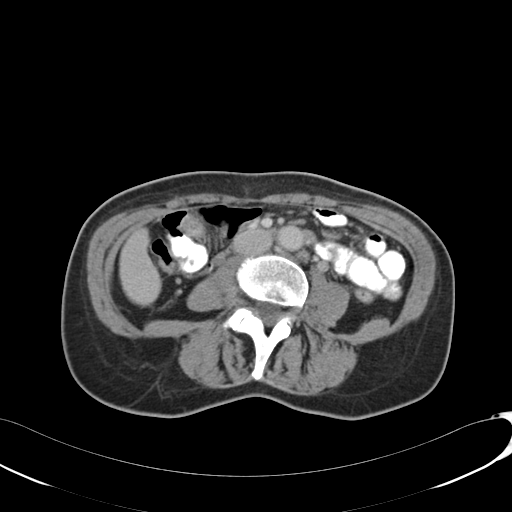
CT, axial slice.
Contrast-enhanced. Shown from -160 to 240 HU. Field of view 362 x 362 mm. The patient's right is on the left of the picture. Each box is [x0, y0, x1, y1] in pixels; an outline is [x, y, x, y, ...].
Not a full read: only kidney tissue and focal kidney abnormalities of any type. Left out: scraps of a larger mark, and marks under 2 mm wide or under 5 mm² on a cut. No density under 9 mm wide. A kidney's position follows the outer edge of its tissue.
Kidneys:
This slice is less than 3 cm below the level of the kidneys and shows no kidney.